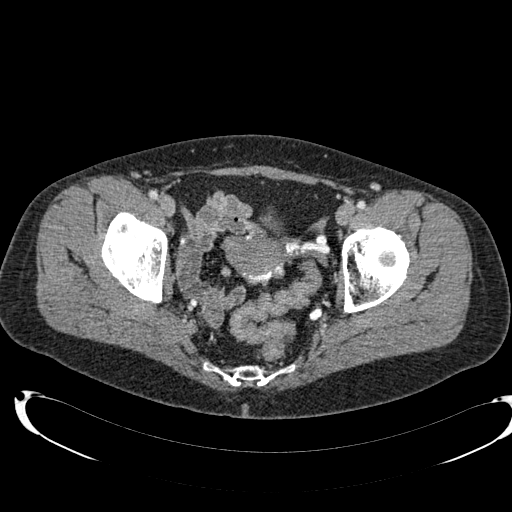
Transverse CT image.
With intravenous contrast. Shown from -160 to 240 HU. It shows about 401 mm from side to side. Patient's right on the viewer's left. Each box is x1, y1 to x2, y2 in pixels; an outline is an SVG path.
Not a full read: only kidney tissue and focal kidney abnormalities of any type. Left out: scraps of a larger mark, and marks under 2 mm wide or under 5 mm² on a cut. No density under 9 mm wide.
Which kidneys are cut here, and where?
The slice lies below the level of the kidneys, by roughly 11 cm; no kidney tissue is cut.
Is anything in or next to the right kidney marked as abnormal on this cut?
No.
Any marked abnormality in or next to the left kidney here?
No.